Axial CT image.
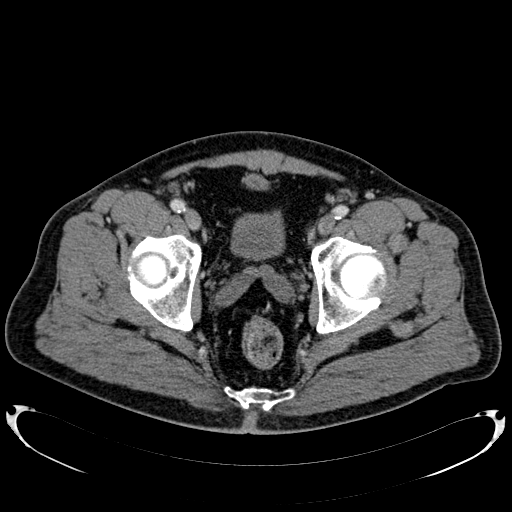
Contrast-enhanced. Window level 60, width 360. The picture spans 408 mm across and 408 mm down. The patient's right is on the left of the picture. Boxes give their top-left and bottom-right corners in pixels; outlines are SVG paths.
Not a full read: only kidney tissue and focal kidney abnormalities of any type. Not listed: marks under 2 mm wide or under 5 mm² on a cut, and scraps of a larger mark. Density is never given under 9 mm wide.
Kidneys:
No kidney is on this slice, which lies about 12 cm below the level of the kidneys.